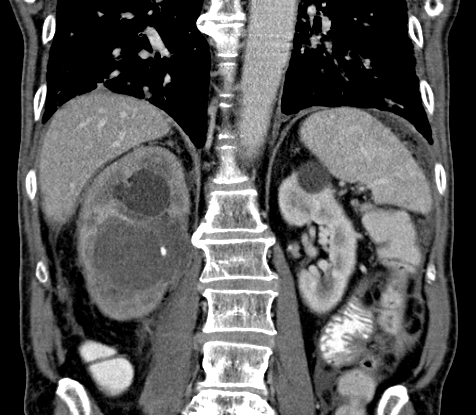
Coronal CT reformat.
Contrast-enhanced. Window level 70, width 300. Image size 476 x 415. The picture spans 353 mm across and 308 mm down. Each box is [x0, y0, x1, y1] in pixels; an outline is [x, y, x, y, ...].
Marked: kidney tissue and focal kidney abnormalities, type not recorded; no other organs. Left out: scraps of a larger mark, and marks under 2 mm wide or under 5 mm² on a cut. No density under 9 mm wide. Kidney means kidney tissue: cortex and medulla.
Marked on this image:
Right kidney tissue: outline [146, 147, 161, 147, 166, 149, 175, 156, 175, 160, 184, 176, 187, 185, 188, 195, 192, 201, 188, 208, 187, 218, 180, 215, 160, 216, 167, 207, 167, 204, 171, 201, 170, 190, 152, 173, 147, 171, 137, 173, 126, 184, 117, 190, 117, 195, 120, 201, 131, 216, 126, 216, 123, 218, 102, 218, 91, 231, 92, 232, 96, 233, 84, 243, 84, 248, 91, 256, 96, 266, 97, 281, 99, 283, 115, 284, 121, 288, 126, 288, 130, 290, 146, 290, 164, 282, 167, 282, 167, 286, 160, 304, 148, 316, 131, 319, 111, 318, 107, 316, 103, 312, 100, 305, 92, 299, 92, 293, 88, 289, 87, 280, 83, 272, 84, 266, 78, 255, 77, 225, 79, 222, 80, 210, 82, 207, 81, 198, 84, 191, 98, 174, 131, 152]. Left kidney tissue: outline [292, 172, 296, 172, 296, 184, 308, 194, 319, 194, 327, 187, 329, 182, 332, 181, 338, 200, 358, 235, 356, 249, 356, 263, 346, 290, 338, 303, 332, 309, 323, 314, 315, 313, 311, 310, 303, 299, 300, 291, 300, 273, 304, 270, 312, 269, 324, 271, 329, 267, 330, 261, 328, 259, 327, 249, 330, 245, 330, 239, 320, 232, 320, 227, 313, 220, 311, 223, 302, 226, 291, 226, 286, 222, 283, 217, 280, 206, 279, 188].
Abnormality of the right kidney, medial part, 81 by 69 mm, outline [173, 215, 181, 215, 187, 218, 186, 230, 190, 245, 190, 250, 186, 257, 187, 266, 179, 278, 174, 278, 172, 281, 161, 283, 156, 287, 144, 291, 134, 291, 125, 288, 120, 288, 114, 284, 97, 282, 96, 267, 91, 257, 85, 251, 84, 242, 96, 233, 95, 232, 91, 231, 101, 218]; about 30 HU inside, hypodense to the adjacent parenchyma (60 HU). Abnormality of the left kidney, upper third, 27 by 26 mm, at [295, 159, 331, 196]; about 10 HU inside, close to water in density. Abnormality of the left kidney, at [321, 281, 329, 286]; only its edge is cut here.